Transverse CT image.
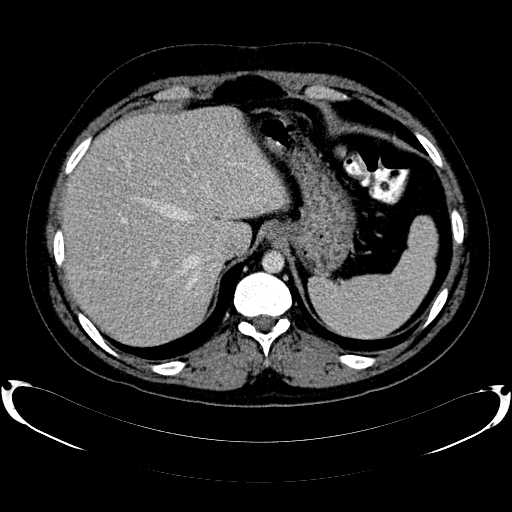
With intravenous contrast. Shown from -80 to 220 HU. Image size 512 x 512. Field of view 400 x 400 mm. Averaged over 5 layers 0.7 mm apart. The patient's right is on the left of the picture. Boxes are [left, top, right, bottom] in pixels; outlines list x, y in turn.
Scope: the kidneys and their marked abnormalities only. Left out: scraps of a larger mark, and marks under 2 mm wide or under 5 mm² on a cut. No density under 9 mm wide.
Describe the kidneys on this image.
No kidney is on this slice, which lies about 5 cm above the level of the kidneys.